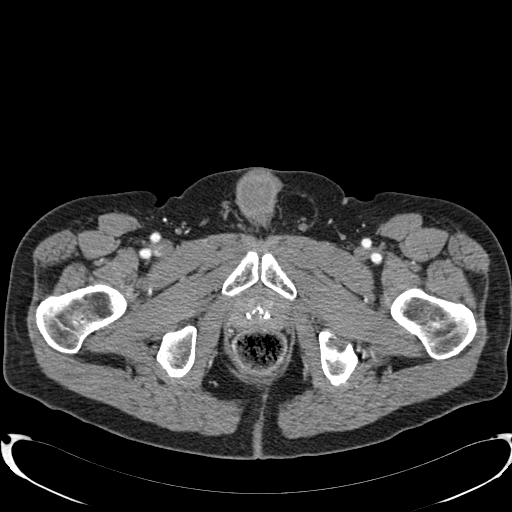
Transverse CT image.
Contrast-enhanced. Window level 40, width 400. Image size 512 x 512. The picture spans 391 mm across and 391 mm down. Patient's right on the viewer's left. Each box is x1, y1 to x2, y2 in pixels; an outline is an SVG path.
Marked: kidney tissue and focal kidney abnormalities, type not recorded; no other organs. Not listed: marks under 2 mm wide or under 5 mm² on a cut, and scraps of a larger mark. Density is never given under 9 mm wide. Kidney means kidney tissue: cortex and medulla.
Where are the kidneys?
No kidney is on this slice, which lies about 20 cm below the level of the kidney.
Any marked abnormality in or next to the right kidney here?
No.
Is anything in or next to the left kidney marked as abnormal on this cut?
No.